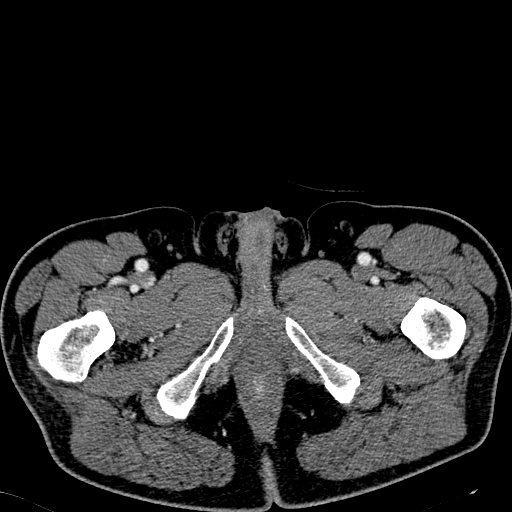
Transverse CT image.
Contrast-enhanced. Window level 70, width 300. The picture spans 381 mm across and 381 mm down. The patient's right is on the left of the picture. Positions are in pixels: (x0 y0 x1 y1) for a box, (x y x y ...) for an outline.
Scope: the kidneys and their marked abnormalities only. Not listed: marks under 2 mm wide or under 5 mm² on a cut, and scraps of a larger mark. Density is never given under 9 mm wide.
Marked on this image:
This slice is about 26 cm below the level of the kidneys and shows no kidney.